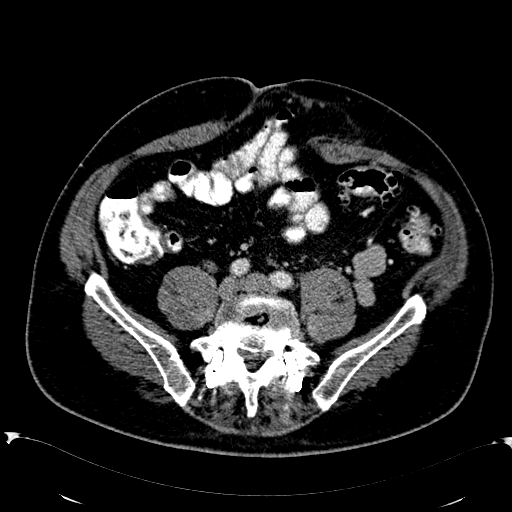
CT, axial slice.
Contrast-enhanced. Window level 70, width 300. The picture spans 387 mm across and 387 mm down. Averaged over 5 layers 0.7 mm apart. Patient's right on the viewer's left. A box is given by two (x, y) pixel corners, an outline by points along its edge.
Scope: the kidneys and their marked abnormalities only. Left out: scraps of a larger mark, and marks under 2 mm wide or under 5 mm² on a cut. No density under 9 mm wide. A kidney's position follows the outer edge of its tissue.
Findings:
This slice is about 6 cm below the level of the kidneys and shows no kidney.